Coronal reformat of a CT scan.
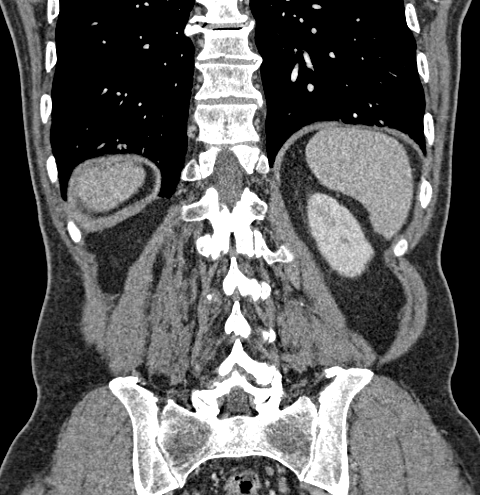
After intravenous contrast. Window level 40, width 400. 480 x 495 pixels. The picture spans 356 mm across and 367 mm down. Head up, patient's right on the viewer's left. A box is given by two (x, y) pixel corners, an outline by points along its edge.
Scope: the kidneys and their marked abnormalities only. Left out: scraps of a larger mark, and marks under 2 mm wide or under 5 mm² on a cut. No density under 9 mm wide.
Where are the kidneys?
The right kidney is not seen on this cut. The left renal parenchyma is at (304, 192)-(376, 279).
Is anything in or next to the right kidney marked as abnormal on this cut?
No.
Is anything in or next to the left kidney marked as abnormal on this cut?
No. No abnormality is recorded in the left kidney on this cut.